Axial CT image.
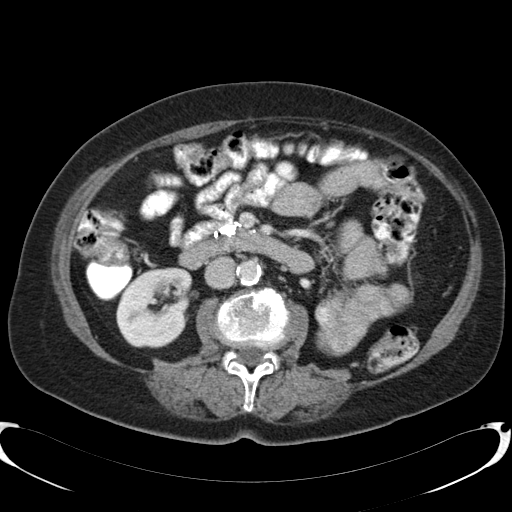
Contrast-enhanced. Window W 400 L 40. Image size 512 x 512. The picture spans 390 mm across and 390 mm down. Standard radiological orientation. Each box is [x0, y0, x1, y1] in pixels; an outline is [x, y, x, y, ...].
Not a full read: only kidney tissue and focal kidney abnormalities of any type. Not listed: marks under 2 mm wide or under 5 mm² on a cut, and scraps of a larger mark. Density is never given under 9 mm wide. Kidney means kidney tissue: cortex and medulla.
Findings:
Right kidney tissue: [114, 266, 194, 350]. The left renal fossa holds no kidney.
No focal abnormality is marked in the right kidney on this image.